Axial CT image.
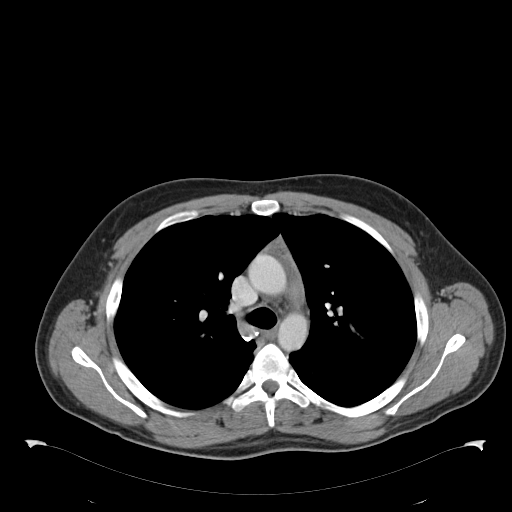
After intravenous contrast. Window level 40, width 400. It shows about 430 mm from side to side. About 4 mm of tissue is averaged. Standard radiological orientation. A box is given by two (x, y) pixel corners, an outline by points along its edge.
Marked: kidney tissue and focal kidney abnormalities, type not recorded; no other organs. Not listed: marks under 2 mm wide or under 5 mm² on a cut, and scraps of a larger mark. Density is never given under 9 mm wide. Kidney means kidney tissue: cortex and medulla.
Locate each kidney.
This slice is about 18 cm above the level of the kidneys and shows no kidney.
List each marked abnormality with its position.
None.